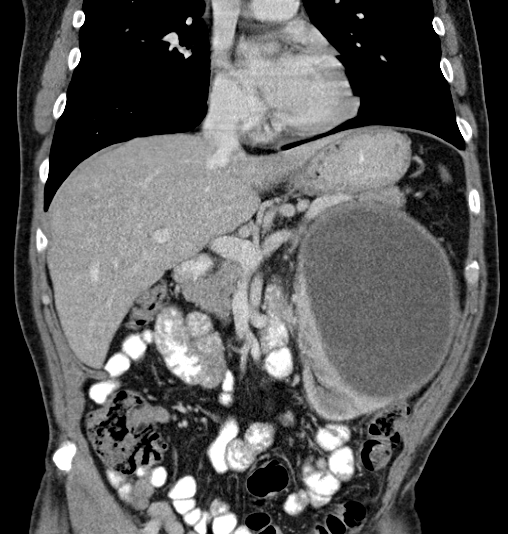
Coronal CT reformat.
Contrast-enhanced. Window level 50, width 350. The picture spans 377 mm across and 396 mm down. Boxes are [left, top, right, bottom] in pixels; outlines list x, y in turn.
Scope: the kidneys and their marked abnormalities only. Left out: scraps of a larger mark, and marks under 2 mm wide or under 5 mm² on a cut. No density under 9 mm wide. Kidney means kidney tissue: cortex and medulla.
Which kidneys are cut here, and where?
No right kidney on this image. Left kidney tissue: outline [296, 262, 299, 263, 305, 279, 304, 294, 321, 336, 320, 346, 324, 357, 334, 367, 337, 375, 343, 380, 341, 383, 348, 386, 348, 389, 350, 391, 354, 392, 362, 398, 370, 398, 377, 401, 385, 402, 383, 406, 348, 420, 333, 420, 325, 418, 316, 413, 312, 408, 305, 391, 301, 360, 300, 329, 293, 312, 293, 305, 296, 296, 293, 286, 294, 268].
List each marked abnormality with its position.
- Lesion of the left kidney, 153 mm, outline [350, 202, 370, 202, 395, 208, 401, 211, 408, 218, 429, 230, 440, 246, 443, 256, 447, 262, 453, 282, 456, 300, 456, 306, 453, 313, 455, 329, 440, 369, 433, 378, 429, 380, 415, 393, 405, 398, 390, 402, 379, 402, 373, 401, 372, 399, 368, 398, 358, 397, 353, 392, 348, 391, 347, 390, 349, 388, 347, 386, 341, 384, 343, 381, 337, 376, 333, 367, 323, 356, 320, 347, 321, 337, 315, 325, 309, 305, 304, 295, 305, 280, 298, 263, 299, 244, 310, 228, 315, 216, 322, 209, 335, 203]; average density 15 HU, hypodense to the adjacent parenchyma (100 HU).